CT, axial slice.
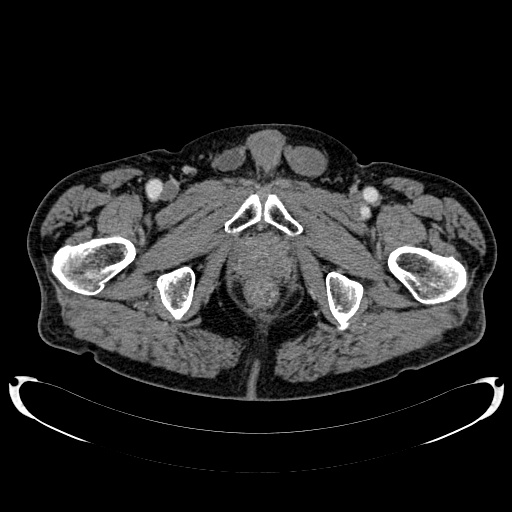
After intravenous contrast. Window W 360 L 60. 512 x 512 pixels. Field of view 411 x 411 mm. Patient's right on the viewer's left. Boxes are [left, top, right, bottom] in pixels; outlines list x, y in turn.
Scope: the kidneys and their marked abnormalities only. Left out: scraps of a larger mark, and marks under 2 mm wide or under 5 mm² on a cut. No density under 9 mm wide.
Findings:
No kidney is on this slice, which lies about 19 cm below the level of the kidneys.